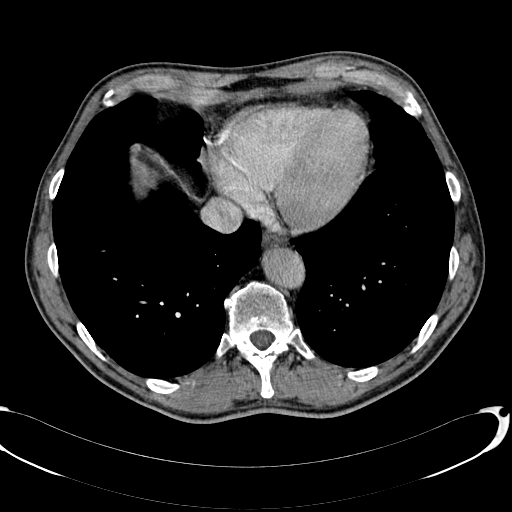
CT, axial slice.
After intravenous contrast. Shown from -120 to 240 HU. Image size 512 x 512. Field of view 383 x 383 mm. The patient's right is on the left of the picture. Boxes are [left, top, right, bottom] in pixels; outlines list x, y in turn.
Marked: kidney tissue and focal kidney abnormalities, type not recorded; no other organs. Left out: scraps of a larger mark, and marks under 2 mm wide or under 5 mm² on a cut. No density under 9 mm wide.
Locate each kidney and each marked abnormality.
The slice lies above the level of the kidneys, by roughly 6 cm; no kidney tissue is cut.